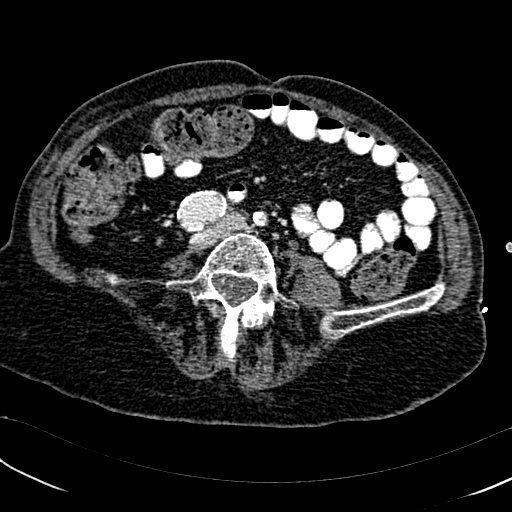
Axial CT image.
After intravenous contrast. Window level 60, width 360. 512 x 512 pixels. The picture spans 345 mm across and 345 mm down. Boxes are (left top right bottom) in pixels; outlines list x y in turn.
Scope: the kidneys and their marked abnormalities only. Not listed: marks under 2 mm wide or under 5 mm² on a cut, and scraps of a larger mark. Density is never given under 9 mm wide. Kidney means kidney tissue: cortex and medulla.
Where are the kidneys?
This slice is about 4 cm below the level of the kidney and shows no kidney.
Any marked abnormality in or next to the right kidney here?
No.
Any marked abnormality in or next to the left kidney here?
No.